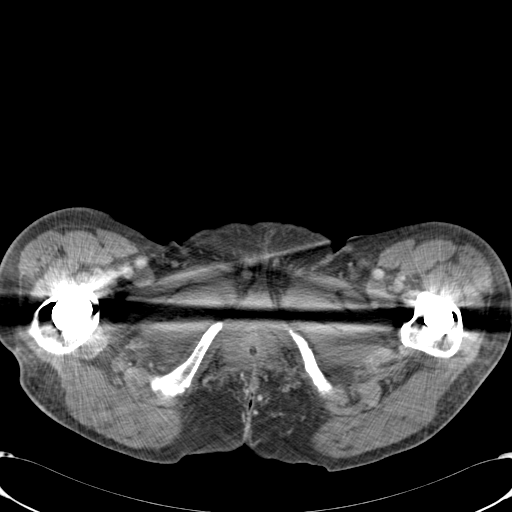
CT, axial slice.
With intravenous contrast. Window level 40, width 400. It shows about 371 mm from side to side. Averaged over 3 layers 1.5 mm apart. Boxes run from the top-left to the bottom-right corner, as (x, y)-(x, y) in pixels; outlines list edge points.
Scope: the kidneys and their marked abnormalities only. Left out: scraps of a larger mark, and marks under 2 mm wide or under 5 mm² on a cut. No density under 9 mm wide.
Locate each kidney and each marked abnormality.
The slice lies below the level of the kidneys, by roughly 21 cm; no kidney tissue is cut.